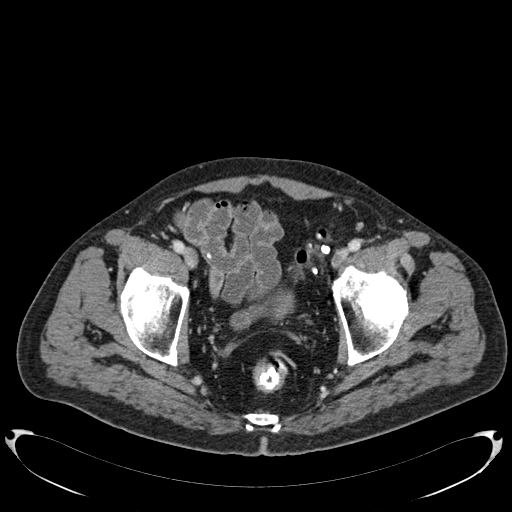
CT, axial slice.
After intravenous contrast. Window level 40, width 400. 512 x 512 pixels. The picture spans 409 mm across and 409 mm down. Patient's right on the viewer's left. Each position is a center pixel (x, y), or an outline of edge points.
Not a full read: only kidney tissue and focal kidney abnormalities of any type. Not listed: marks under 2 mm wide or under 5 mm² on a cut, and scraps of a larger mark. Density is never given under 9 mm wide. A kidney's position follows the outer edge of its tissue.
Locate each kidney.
This slice is roughly 15 cm below the level of the kidneys and shows no kidney.
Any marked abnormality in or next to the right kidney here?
No.
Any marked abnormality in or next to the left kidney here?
No.